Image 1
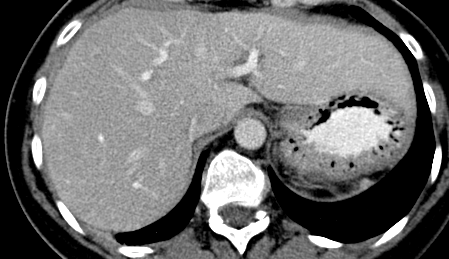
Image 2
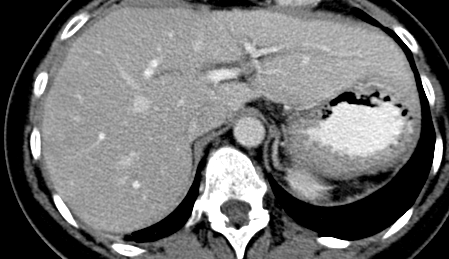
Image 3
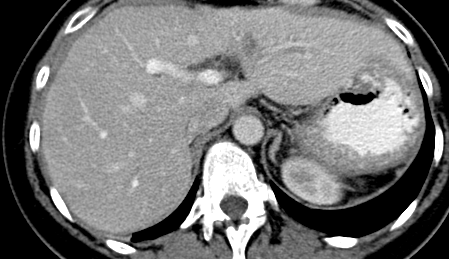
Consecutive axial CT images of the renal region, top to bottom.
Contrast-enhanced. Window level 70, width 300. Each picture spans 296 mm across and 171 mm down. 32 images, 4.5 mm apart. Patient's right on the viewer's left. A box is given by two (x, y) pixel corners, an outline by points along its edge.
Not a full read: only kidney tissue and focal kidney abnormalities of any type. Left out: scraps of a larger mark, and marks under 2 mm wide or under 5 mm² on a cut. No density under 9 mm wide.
The left kidney comes into view on image 2. On image 2, left kidney (285, 167)-(328, 201). No lesion is marked on images 1 to 3.
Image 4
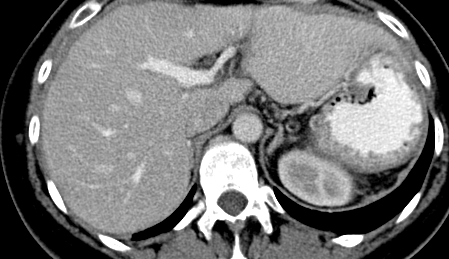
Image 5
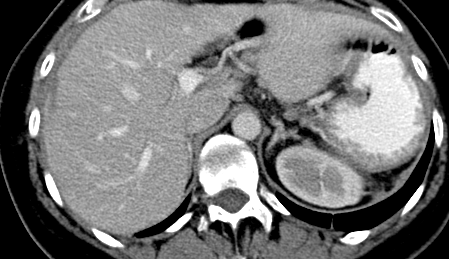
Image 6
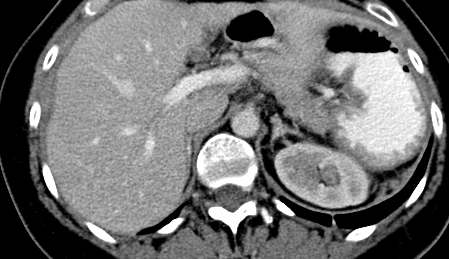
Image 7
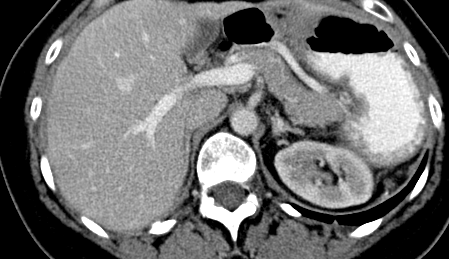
On image 4, left kidney (277, 150)-(356, 208). No lesion is marked on images 4 to 7.
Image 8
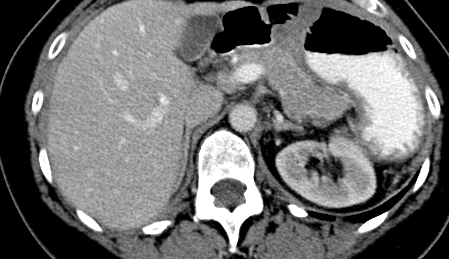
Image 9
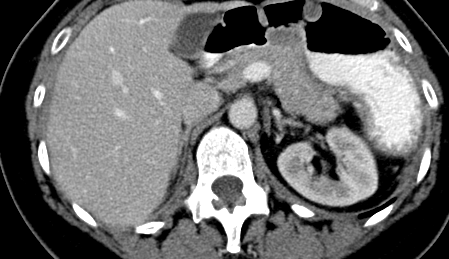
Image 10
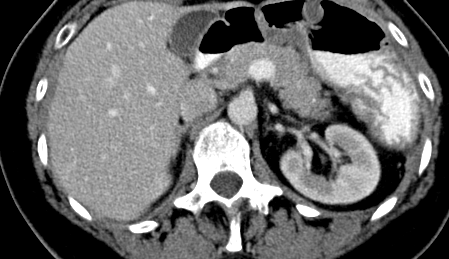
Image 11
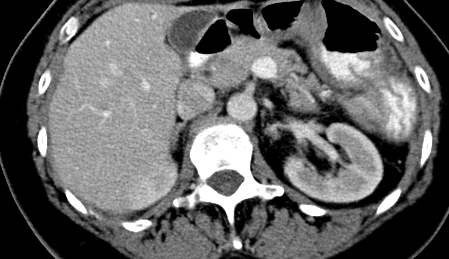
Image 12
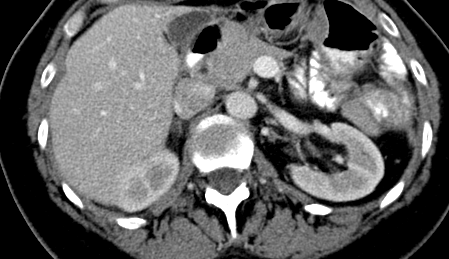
Right kidney: first seen on image 10. On image 10, right kidney (149, 174)-(174, 201) and left kidney (278, 123)-(382, 206). No lesion is marked on images 8 to 12.
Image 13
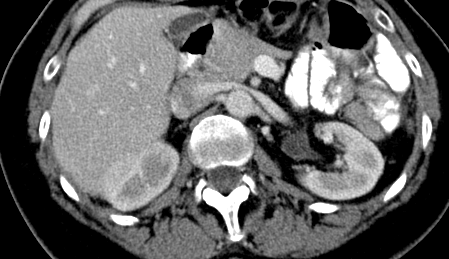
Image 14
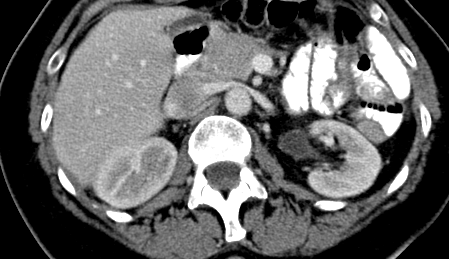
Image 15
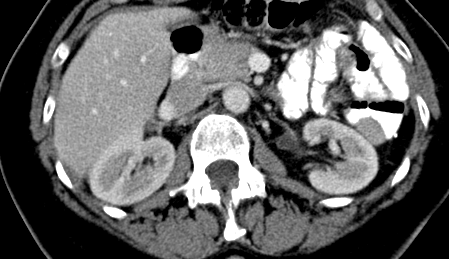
Image 14: right kidney (93, 135)-(180, 211) and left kidney (306, 118)-(384, 200). Images 13 to 15: no lesion recorded.
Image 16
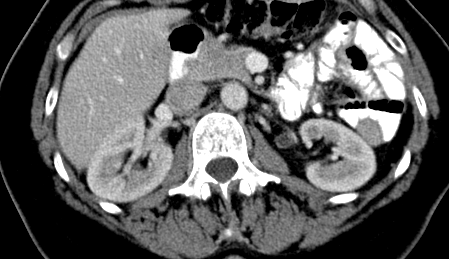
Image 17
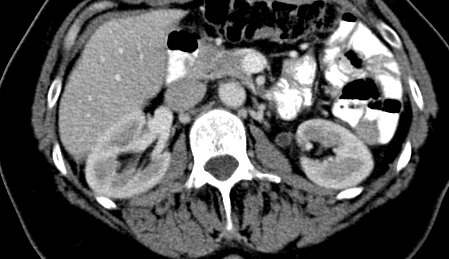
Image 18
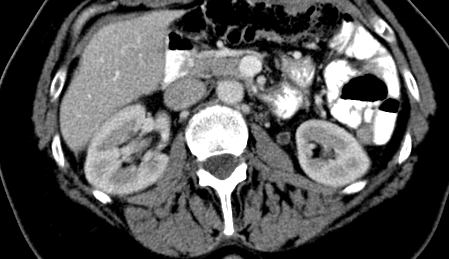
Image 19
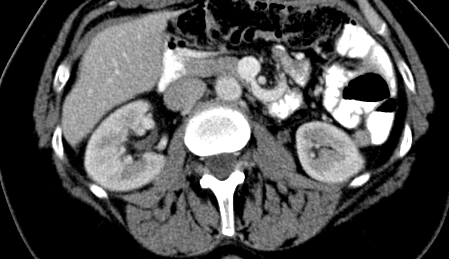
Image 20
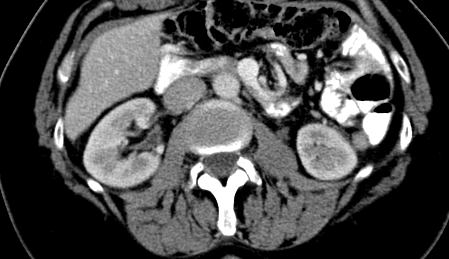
On image 19, right kidney (83, 99)-(168, 194) and left kidney (294, 119)-(366, 185). Images 16 to 20: no lesion recorded.
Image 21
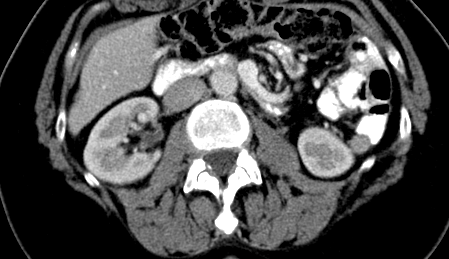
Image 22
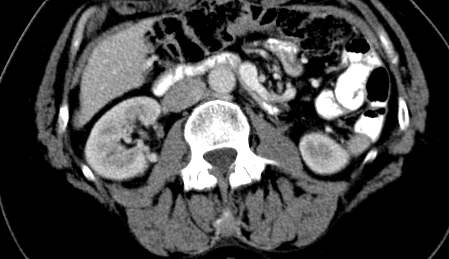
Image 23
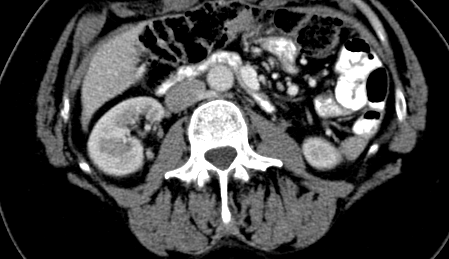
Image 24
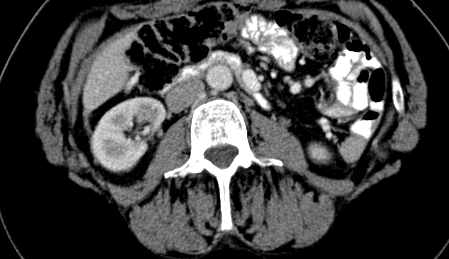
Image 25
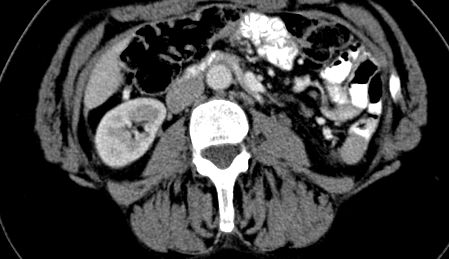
On image 23, right kidney (86, 95)-(165, 178) and left kidney (300, 136)-(344, 172). No lesion is marked on images 21 to 25. The left kidney ends on image 24.
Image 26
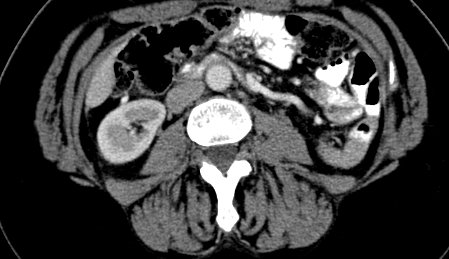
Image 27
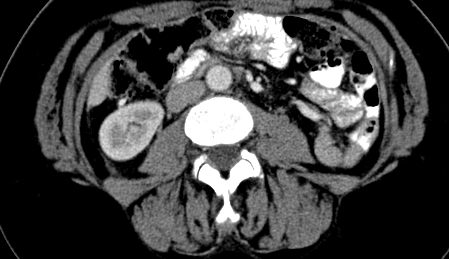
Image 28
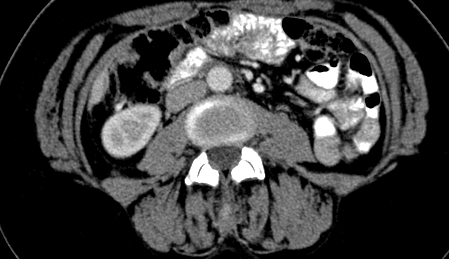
Image 28: right kidney (100, 101)-(162, 160). No lesion is marked on images 26 to 28.
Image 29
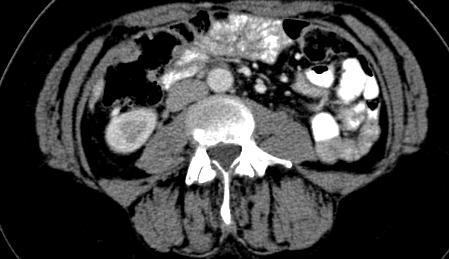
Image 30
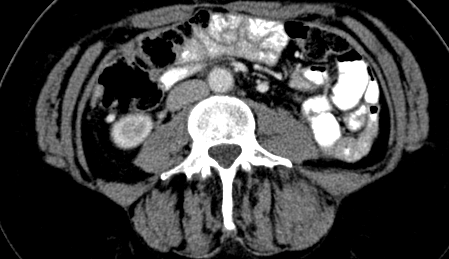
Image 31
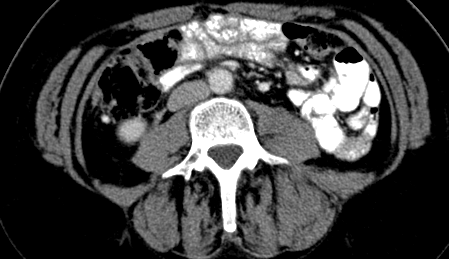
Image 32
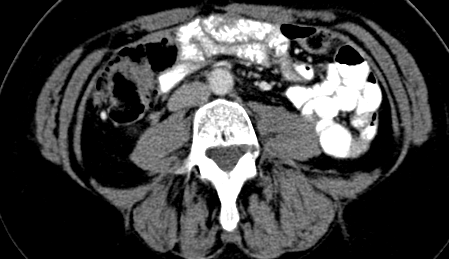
On image 31, right kidney (116, 116)-(149, 144). Images 29 to 32: no lesion recorded. Right kidney: last seen on image 31.
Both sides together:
Right kidney: about 11 cm long, about 130 mL of kidney tissue, no marked lesions.
The left kidney measures about 11 cm from pole to pole (tissue volume about 140 mL), with no marked lesions.